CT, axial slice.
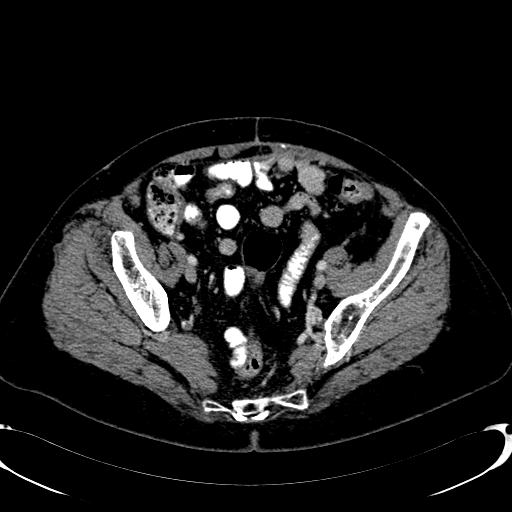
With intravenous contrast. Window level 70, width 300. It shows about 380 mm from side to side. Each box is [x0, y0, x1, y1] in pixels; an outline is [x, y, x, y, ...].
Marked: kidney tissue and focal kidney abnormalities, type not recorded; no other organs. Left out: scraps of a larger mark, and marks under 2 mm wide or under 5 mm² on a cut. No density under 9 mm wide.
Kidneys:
This slice is roughly 10 cm below the level of the kidneys and shows no kidney.